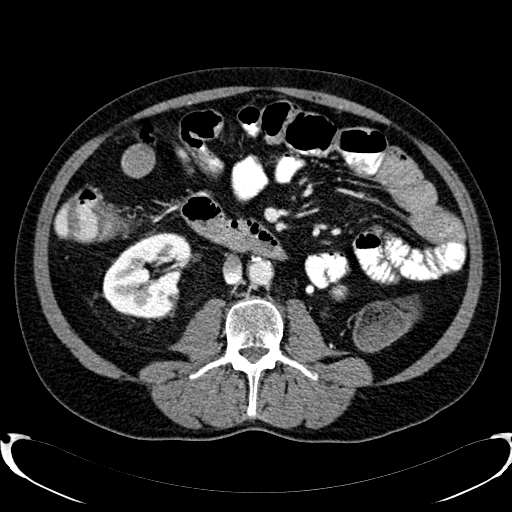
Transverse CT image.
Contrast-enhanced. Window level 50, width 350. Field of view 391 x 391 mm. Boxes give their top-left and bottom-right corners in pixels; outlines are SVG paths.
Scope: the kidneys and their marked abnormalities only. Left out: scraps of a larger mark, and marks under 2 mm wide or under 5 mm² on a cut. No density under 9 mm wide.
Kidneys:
Right kidney tissue: x1=101 y1=232 x2=193 y2=320, at the level of its interpolar region. The left renal fossa holds no kidney.
Focal lesion of the right kidney, posteromedial part, 8 x 6 mm, at x1=166 y1=293 x2=179 y2=303.